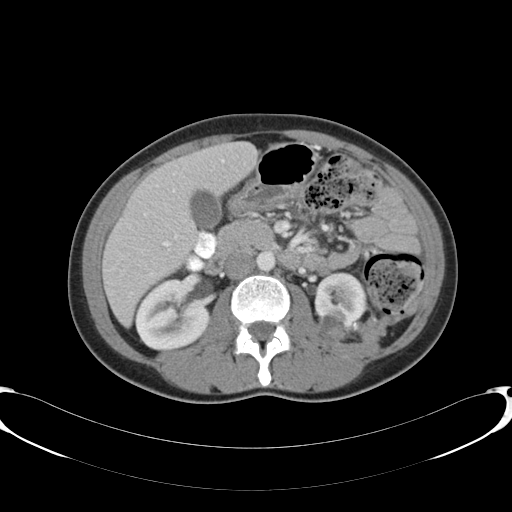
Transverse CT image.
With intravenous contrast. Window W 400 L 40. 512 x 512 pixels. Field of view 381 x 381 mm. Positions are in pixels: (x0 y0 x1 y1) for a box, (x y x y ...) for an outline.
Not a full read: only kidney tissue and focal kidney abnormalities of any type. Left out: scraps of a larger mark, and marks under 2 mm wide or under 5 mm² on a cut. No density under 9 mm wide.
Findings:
Right kidney tissue: outline (172 280 179 280 183 282 188 286 189 291 186 297 180 303 179 308 175 303 169 305 175 308 177 314 179 316 183 313 185 308 199 306 204 308 208 312 208 322 206 328 200 336 188 344 176 348 157 349 148 345 138 333 137 312 142 302 152 292 164 283), cut through its middle third. Left kidney tissue: outline (336 274 353 275 360 286 364 289 365 297 365 307 361 317 354 322 348 337 345 340 340 341 335 339 342 331 346 330 346 327 344 326 345 325 339 319 336 319 328 315 324 316 321 319 315 309 315 299 319 289 319 284 321 284 328 277).
[{"finding": "lesion", "kidney": "left", "size": "21 by 16 mm", "density": "attenuation near 35 HU, darker than the nearby kidney tissue (about 120 HU)", "location": "(317 314 347 338)"},
{"finding": "lesion", "kidney": "left", "site": "posterolateral part", "size": "22 by 18 mm", "density": "mean about 60 HU, darker than the nearby kidney tissue (about 140 HU)", "location": "(355 316 387 343)"}]
No lesion is recorded in the right kidney on this cut.